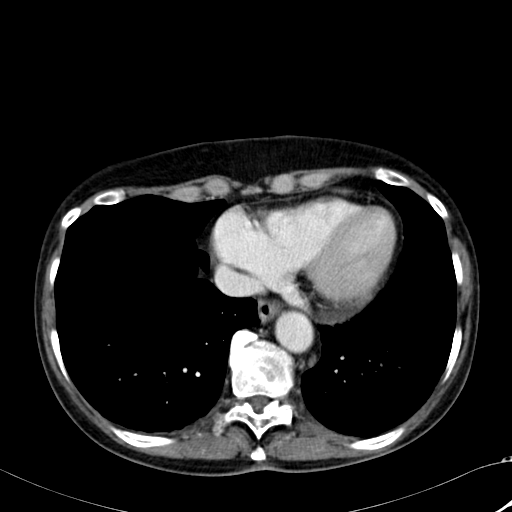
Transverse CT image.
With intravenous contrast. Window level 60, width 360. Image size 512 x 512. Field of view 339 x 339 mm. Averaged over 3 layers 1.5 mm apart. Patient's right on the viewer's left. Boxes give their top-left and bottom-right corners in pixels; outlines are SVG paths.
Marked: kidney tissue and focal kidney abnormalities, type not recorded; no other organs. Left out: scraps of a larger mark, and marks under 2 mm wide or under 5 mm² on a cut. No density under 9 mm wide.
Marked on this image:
This slice is roughly 6 cm above the level of the kidney and shows no kidney.